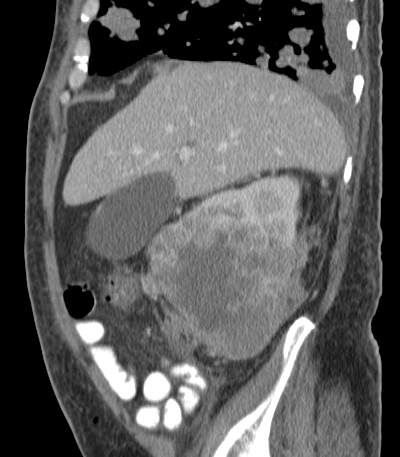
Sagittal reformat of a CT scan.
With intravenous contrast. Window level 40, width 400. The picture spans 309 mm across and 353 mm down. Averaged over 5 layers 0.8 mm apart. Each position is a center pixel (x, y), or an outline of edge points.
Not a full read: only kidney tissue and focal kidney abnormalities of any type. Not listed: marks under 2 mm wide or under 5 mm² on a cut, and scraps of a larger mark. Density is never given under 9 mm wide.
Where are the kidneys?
Right kidney tissue: outline (281, 176) (288, 176) (296, 180) (300, 185) (300, 196) (298, 199) (297, 208) (298, 219) (296, 223) (296, 229) (298, 235) (290, 248) (283, 248) (283, 245) (281, 243) (273, 243) (274, 239) (268, 236) (268, 233) (264, 231) (264, 228) (262, 226) (258, 224) (251, 224) (248, 222) (242, 222) (240, 218) (237, 215) (243, 212) (243, 210) (241, 208) (233, 206) (201, 206) (196, 208) (197, 204) (221, 192) (230, 189) (240, 189) (255, 181) (264, 178).
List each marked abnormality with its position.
The right kidney has a focal abnormality of 13.3 x 12.2 cm, outline (199, 206) (236, 206) (243, 208) (243, 214) (234, 215) (241, 217) (241, 220) (244, 222) (262, 225) (264, 229) (268, 232) (269, 236) (274, 238) (273, 242) (282, 243) (285, 248) (288, 248) (298, 235) (304, 236) (311, 244) (311, 249) (309, 252) (310, 259) (302, 266) (302, 275) (298, 279) (300, 285) (304, 289) (308, 290) (309, 295) (301, 307) (295, 313) (288, 317) (285, 320) (284, 324) (276, 330) (273, 338) (269, 340) (263, 348) (260, 349) (259, 354) (251, 358) (218, 358) (210, 356) (209, 354) (211, 353) (211, 352) (206, 348) (186, 348) (201, 345) (195, 344) (196, 342) (188, 337) (181, 338) (178, 340) (178, 342) (169, 342) (165, 338) (167, 335) (160, 327) (165, 323) (164, 314) (161, 306) (163, 303) (159, 301) (164, 297) (144, 291) (143, 280) (148, 276) (149, 272) (152, 272) (154, 270) (154, 268) (152, 266) (152, 257) (145, 253) (146, 249) (149, 247) (151, 241) (157, 235) (157, 232) (164, 226) (172, 225) (181, 221) (192, 209) (197, 208); attenuation near 40 HU, lower than the kidney tissue beside it (about 105 HU).